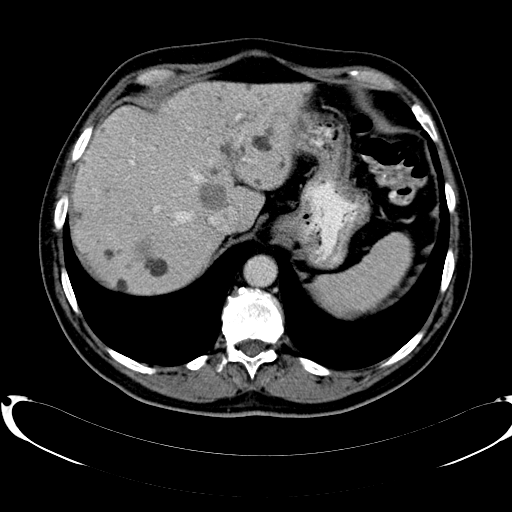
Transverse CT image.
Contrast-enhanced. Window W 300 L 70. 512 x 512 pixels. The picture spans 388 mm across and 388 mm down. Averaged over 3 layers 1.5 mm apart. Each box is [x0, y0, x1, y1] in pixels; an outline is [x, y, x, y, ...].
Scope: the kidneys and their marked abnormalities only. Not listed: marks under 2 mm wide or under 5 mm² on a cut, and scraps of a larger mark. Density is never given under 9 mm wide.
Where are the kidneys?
No kidney is on this slice, which lies about 5 cm above the level of the kidneys.
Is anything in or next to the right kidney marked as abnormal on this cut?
No.
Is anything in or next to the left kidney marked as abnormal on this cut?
No.